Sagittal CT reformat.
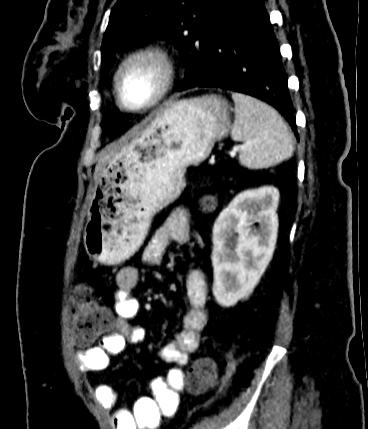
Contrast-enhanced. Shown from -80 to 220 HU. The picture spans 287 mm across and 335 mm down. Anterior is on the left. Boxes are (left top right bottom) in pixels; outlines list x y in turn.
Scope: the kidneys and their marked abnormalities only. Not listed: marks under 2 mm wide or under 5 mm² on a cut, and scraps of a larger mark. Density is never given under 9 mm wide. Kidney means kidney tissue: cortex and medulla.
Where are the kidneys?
The left renal parenchyma is at (210 183 281 309).
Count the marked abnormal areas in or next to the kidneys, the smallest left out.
None.
No lesion is recorded in the left kidney on this cut.